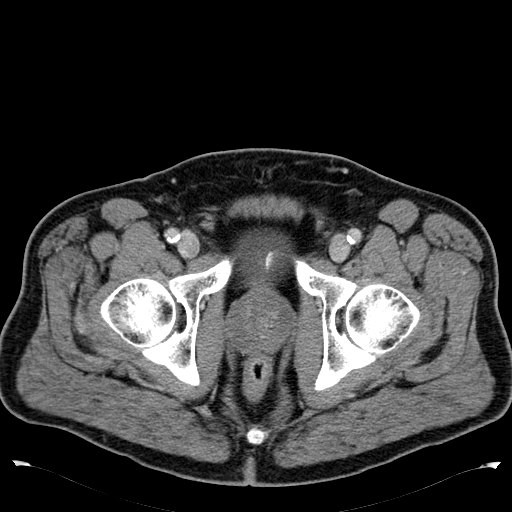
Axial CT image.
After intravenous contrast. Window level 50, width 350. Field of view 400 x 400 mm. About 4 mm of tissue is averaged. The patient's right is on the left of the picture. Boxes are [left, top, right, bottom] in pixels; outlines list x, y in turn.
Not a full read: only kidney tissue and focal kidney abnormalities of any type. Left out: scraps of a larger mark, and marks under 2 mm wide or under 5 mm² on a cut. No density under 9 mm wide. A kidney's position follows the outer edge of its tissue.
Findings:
The slice lies below the level of the kidneys, by roughly 18 cm; no kidney tissue is cut.